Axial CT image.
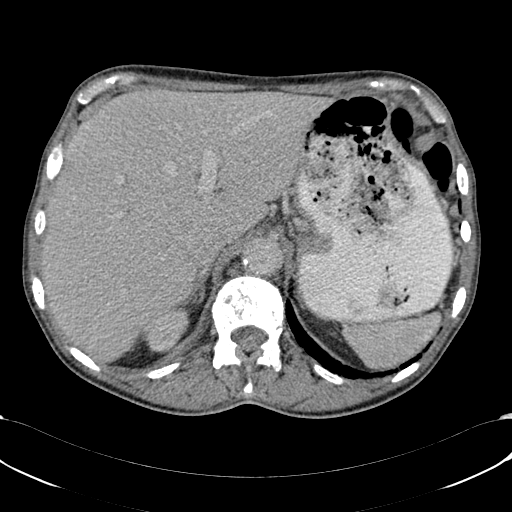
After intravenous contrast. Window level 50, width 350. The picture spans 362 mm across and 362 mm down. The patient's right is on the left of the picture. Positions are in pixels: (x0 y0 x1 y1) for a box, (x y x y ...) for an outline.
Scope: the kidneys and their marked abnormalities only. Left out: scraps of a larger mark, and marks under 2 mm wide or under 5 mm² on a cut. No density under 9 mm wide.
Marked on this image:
Right kidney (145 310 190 354), cut through its upper pole. The left kidney is not seen on this cut.
No abnormality is recorded in the right kidney on this cut.